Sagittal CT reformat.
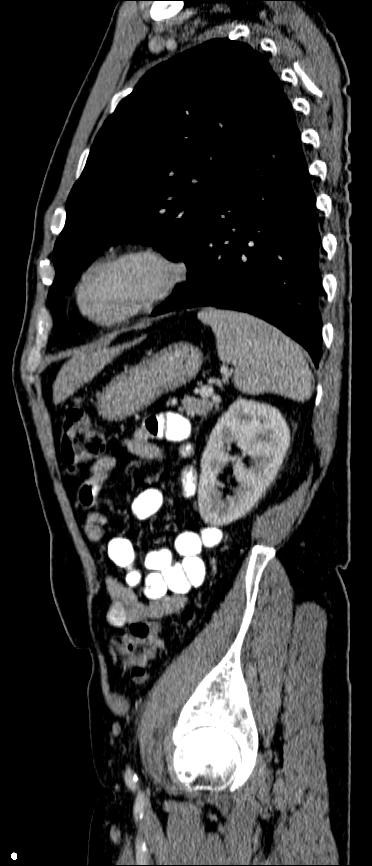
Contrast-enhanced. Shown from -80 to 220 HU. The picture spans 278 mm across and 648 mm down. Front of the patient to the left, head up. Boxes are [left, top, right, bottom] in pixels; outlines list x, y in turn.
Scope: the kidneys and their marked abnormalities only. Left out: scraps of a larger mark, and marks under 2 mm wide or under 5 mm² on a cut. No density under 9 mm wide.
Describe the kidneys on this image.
Left kidney tissue: outline [240, 399, 255, 399, 257, 401, 261, 401, 263, 403, 275, 407, 288, 425, 288, 428, 290, 430, 289, 443, 286, 453, 277, 470, 274, 481, 265, 490, 246, 515, 244, 515, 229, 525, 219, 525, 214, 527, 212, 525, 208, 525, 202, 519, 199, 511, 198, 485, 201, 474, 202, 455, 206, 450, 214, 425, 218, 419, 223, 413, 226, 412, 230, 405].
No abnormality is recorded in the left kidney on this cut.